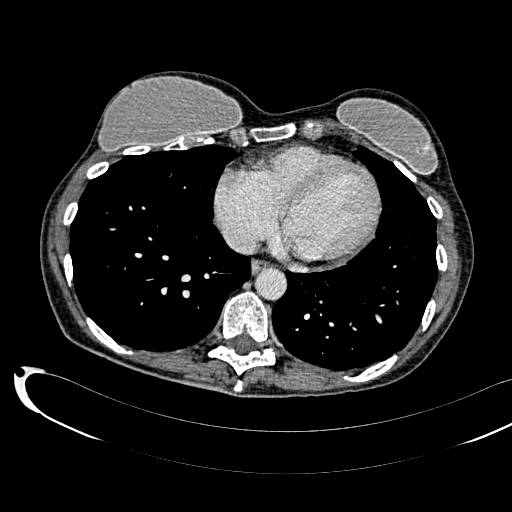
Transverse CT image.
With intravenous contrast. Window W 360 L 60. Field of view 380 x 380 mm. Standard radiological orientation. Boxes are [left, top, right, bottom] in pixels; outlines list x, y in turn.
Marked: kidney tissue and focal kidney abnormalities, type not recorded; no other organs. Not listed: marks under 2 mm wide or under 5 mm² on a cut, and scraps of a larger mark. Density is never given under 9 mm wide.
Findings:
The slice lies above the level of the kidneys, by roughly 6 cm; no kidney tissue is cut.